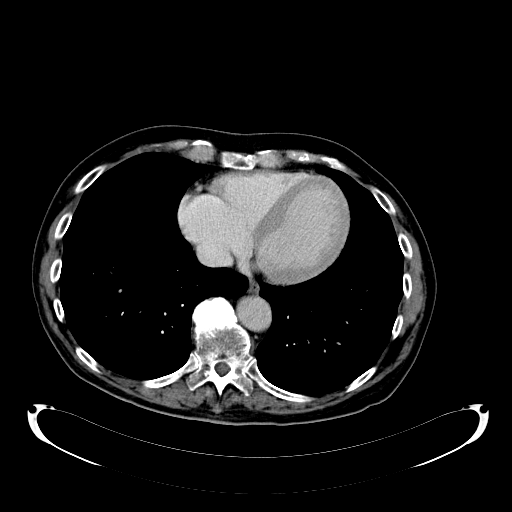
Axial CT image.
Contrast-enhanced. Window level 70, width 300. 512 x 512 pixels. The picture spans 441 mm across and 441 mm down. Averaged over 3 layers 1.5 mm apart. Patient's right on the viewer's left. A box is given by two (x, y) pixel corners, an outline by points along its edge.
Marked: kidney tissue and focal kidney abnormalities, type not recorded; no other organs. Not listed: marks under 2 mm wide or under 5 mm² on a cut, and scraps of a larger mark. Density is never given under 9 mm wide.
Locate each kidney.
The slice lies above the level of the kidneys, by roughly 6 cm; no kidney tissue is cut.
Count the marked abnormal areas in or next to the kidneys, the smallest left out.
None.